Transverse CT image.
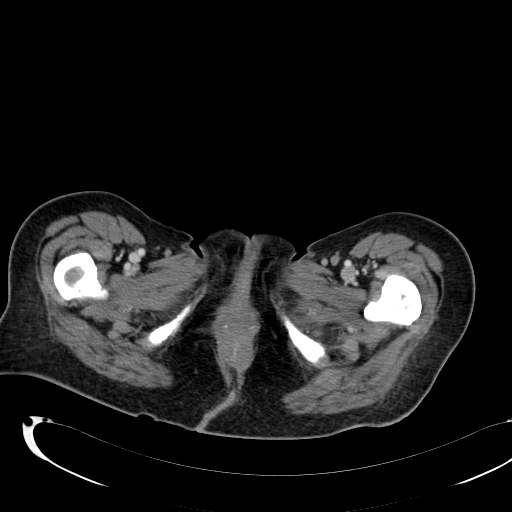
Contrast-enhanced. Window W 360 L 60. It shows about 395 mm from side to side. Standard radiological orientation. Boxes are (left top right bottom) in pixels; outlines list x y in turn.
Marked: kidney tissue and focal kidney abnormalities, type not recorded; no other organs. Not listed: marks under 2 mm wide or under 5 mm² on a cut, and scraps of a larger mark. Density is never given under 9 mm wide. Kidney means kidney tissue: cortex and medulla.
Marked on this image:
The slice lies below the level of the kidneys, by roughly 20 cm; no kidney tissue is cut.